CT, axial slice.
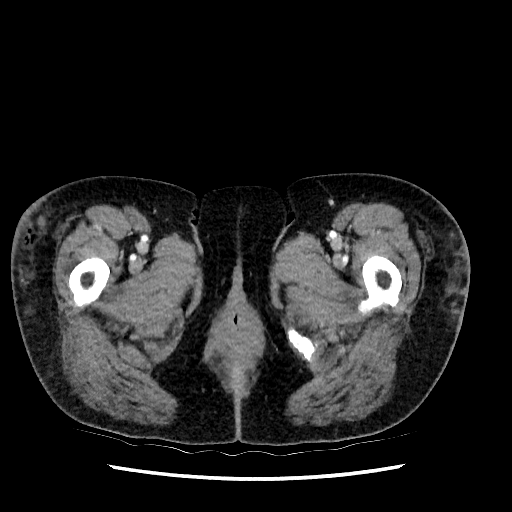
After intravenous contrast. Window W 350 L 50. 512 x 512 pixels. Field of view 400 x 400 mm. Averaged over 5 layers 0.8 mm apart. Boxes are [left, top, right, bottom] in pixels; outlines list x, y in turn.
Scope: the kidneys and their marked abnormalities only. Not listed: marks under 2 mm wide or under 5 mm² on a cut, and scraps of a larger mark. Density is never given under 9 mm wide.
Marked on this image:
This slice is about 20 cm below the level of the kidneys and shows no kidney.